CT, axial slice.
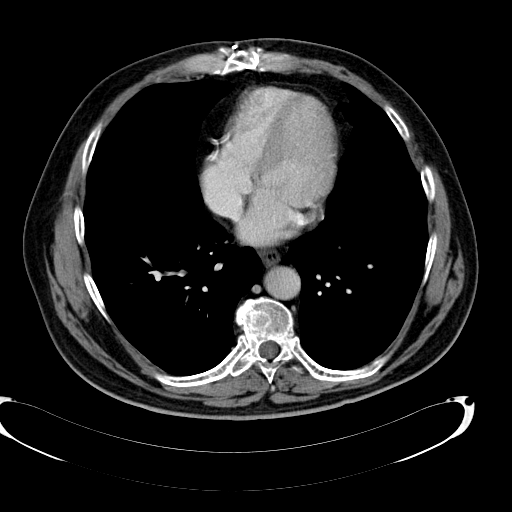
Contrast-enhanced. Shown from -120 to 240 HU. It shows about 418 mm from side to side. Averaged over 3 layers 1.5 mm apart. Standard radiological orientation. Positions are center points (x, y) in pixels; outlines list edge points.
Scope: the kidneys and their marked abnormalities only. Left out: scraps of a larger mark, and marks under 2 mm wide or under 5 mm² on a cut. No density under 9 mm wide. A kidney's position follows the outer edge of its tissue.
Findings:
No kidney is on this slice, which lies roughly 10 cm above the level of the kidneys.